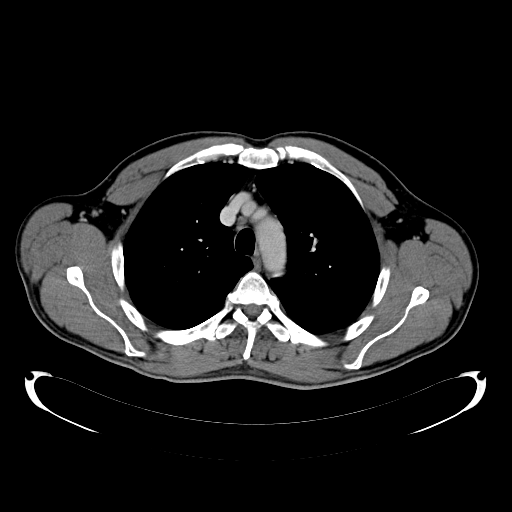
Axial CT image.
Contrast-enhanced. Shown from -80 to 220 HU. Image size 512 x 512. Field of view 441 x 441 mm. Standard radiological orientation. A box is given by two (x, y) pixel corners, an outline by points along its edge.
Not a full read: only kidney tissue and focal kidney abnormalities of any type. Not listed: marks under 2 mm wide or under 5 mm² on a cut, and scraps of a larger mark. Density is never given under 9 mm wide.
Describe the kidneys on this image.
The slice lies above the level of the kidneys, by about 22 cm; no kidney tissue is cut.